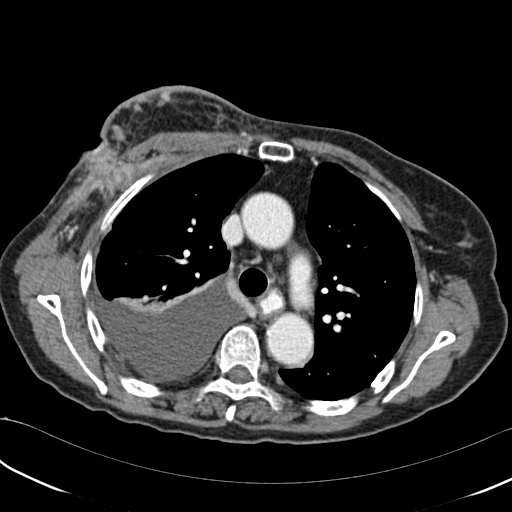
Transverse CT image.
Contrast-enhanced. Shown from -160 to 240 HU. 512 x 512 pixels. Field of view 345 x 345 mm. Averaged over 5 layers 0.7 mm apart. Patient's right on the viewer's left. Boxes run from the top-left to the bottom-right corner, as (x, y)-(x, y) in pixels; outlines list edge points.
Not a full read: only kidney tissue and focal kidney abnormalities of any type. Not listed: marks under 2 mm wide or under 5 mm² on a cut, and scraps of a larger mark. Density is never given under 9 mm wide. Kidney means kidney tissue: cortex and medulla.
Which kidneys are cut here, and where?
No kidney is on this slice, which lies roughly 16 cm above the level of the kidney.
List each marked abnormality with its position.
None.